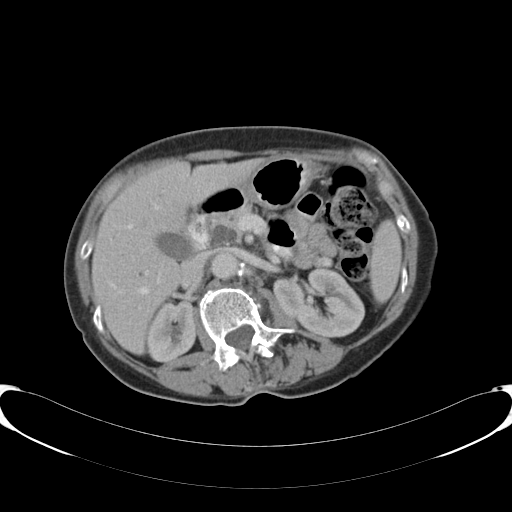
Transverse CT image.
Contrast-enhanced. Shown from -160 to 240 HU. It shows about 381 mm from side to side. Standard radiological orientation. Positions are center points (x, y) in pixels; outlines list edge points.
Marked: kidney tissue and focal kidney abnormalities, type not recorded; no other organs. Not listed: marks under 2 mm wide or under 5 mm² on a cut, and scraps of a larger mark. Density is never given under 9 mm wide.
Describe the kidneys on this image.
Right kidney tissue: outline (180, 302) (189, 302) (193, 306) (196, 327) (195, 341) (192, 348) (179, 357) (168, 362) (156, 362) (149, 354) (147, 343) (148, 329) (157, 312) (164, 305) (177, 305); the slice crosses its upper pole. Left kidney tissue: outline (317, 269) (329, 269) (340, 275) (359, 297) (365, 307) (365, 315) (359, 328) (347, 336) (325, 337) (306, 329) (298, 322) (295, 317) (287, 314) (281, 308) (275, 296) (274, 284) (281, 279) (288, 280) (299, 285) (303, 289) (303, 301) (305, 304) (319, 314) (328, 316) (329, 313) (323, 296) (313, 292) (310, 287) (309, 275) (314, 270), cut through its interpolar region.
No focal abnormality is marked in either kidney on this image.